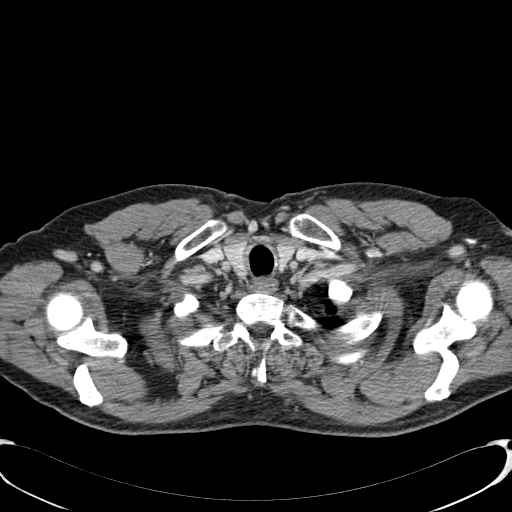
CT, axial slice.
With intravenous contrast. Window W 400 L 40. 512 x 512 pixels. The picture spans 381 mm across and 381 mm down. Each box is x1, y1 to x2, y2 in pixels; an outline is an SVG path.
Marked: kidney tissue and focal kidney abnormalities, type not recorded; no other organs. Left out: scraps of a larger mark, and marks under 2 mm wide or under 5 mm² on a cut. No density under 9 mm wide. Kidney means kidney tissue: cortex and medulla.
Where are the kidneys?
This slice is roughly 28 cm above the level of the kidneys and shows no kidney.
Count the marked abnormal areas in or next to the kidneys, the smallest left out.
None.